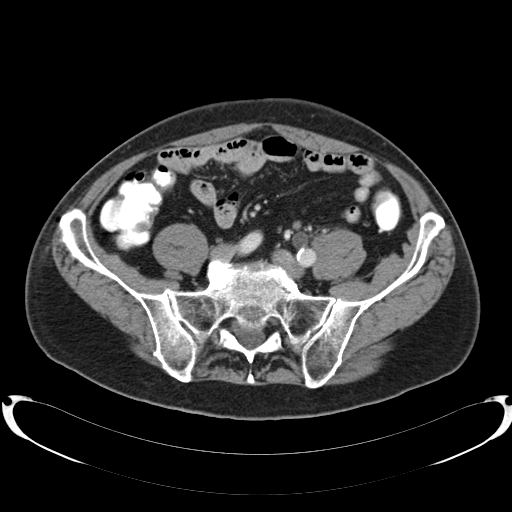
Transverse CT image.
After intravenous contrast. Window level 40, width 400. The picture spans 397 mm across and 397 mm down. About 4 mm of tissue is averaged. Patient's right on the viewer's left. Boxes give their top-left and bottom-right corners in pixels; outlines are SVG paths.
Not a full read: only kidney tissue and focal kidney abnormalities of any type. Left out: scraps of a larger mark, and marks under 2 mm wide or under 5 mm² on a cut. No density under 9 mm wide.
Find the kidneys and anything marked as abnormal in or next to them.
This slice is roughly 6 cm below the level of the kidneys and shows no kidney.